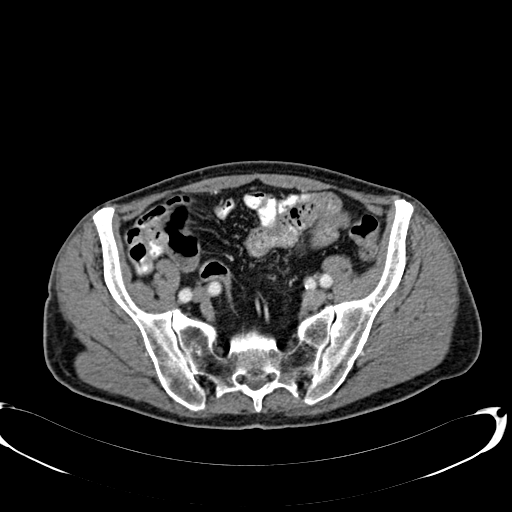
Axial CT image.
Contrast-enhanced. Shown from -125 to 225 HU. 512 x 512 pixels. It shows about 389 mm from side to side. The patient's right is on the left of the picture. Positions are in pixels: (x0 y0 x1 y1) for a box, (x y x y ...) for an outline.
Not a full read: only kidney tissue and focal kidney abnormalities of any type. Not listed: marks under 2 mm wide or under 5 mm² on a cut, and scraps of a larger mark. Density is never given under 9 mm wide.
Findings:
The slice lies below the level of the kidney, by about 9 cm; no kidney tissue is cut.